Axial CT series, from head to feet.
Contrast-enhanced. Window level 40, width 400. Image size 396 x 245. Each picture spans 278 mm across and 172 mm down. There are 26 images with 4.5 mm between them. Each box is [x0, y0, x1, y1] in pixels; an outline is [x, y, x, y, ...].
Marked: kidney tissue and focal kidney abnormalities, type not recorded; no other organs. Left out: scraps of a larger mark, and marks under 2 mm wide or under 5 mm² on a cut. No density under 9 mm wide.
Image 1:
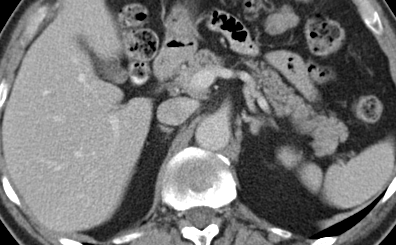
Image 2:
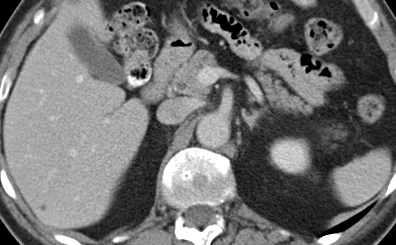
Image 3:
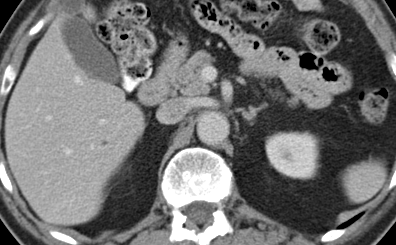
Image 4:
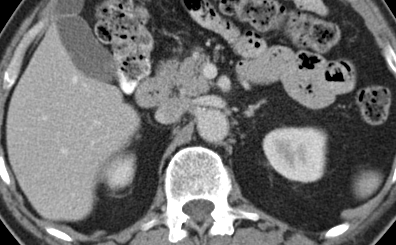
The left kidney comes into view on image 1. Right kidney: first seen on image 4. On image 3, left kidney [264, 132, 319, 180]. No focal lesion is marked on images 1 to 4.
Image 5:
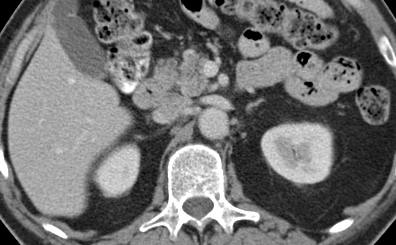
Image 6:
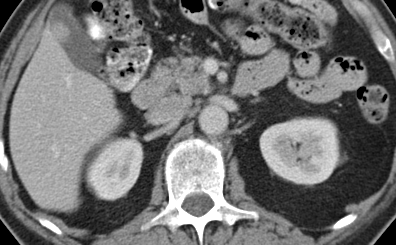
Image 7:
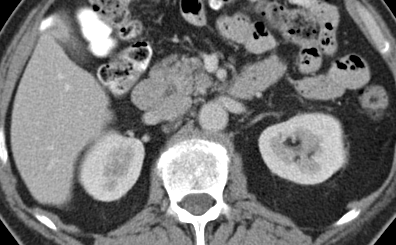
Image 5: right kidney [94, 143, 141, 197] and left kidney [260, 120, 335, 186]. No focal lesion is marked on images 5 to 7.
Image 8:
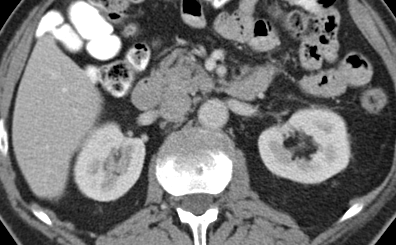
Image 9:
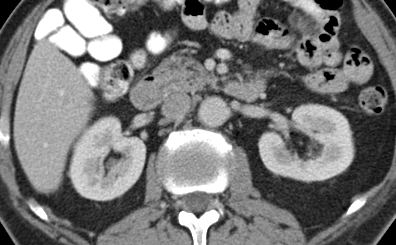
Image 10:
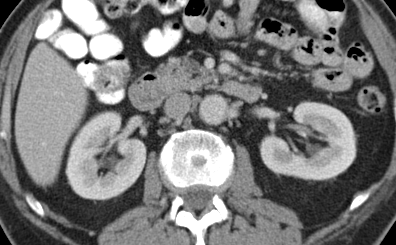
Image 8: right kidney [73, 120, 147, 203] and left kidney [256, 106, 352, 186]. No focal lesion is marked on images 8 to 10.
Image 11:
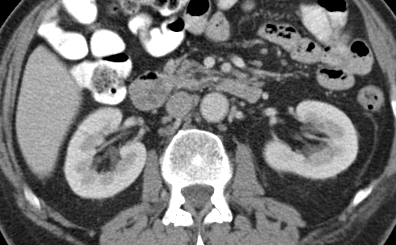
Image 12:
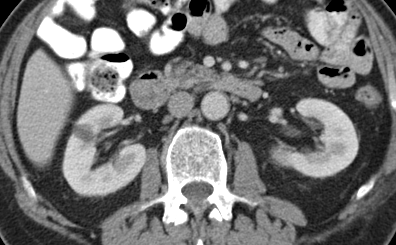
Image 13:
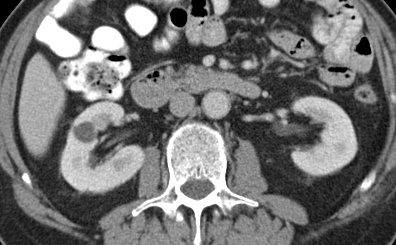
On image 11, right kidney [63, 106, 148, 200] and left kidney [263, 99, 359, 181]. The right kidney shows a focal lesion that goes on past image 13.
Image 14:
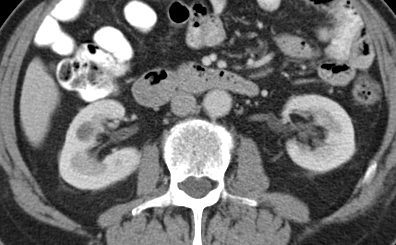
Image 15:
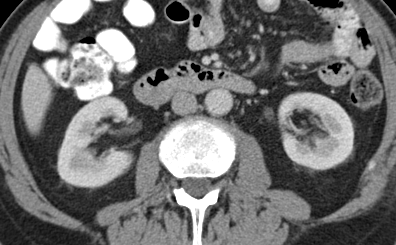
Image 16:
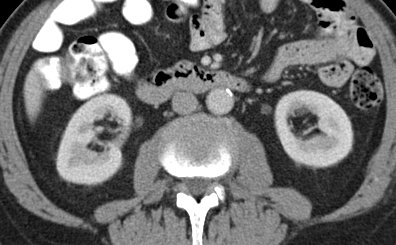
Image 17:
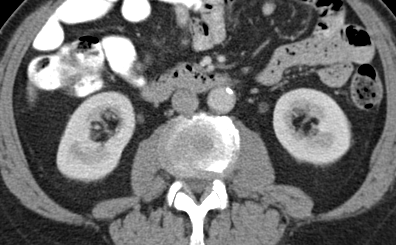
On image 16, right kidney [54, 92, 134, 187] and left kidney [273, 88, 355, 169]. Focal lesion of the right kidney, anterolateral interpolar region, 18 by 15 mm, seen from image 12 to 14; on image 13 it is at [71, 120, 98, 144]; about 15 HU inside, hypodense to the adjacent parenchyma (145 HU).
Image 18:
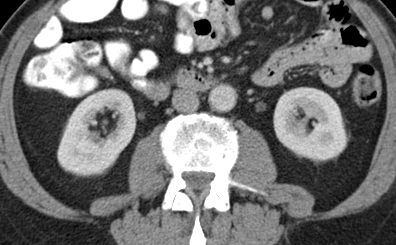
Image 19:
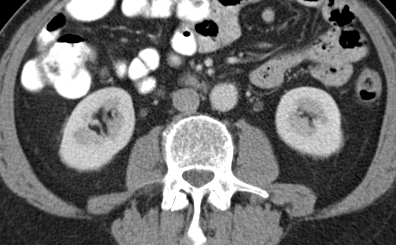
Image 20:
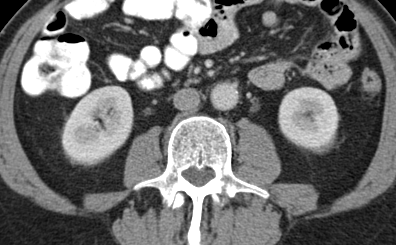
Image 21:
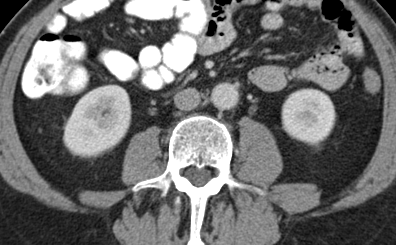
On image 19, right kidney [57, 85, 137, 173] and left kidney [274, 85, 345, 159].
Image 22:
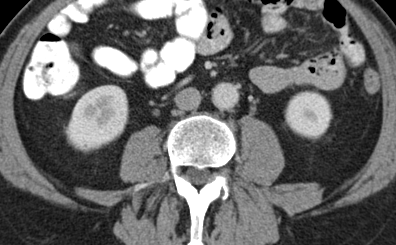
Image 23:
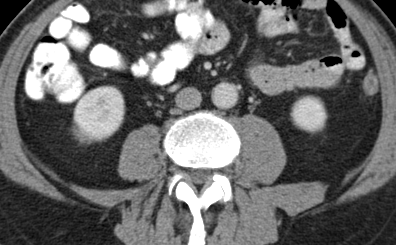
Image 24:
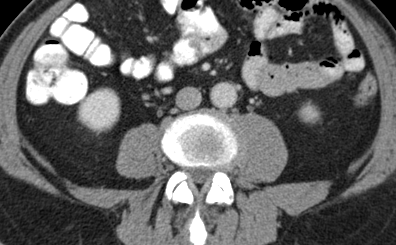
Image 22: right kidney [66, 83, 130, 152] and left kidney [284, 90, 334, 140]. The left kidney ends on image 24.
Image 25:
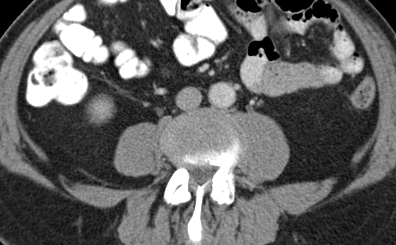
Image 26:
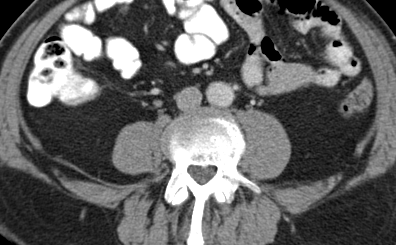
On image 25, right kidney [86, 93, 115, 124]. No focal lesion is marked on images 25 to 26. Right kidney: last seen on image 25.
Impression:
Right kidney: about 11.5 cm long, about 160 mL of kidney tissue, one marked focal lesion seen on these images.
Left kidney: about 11.5 cm long, about 160 mL of kidney tissue, no marked focal lesions.